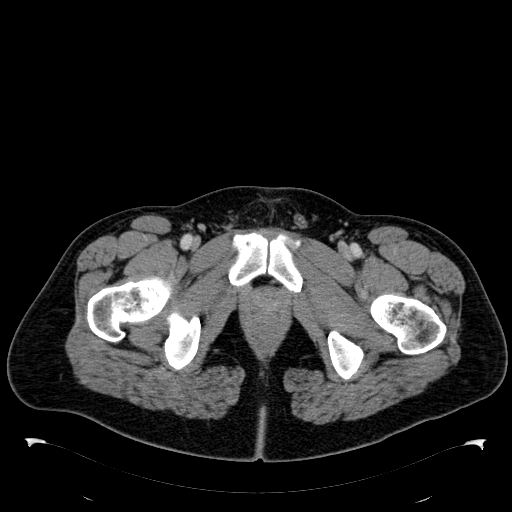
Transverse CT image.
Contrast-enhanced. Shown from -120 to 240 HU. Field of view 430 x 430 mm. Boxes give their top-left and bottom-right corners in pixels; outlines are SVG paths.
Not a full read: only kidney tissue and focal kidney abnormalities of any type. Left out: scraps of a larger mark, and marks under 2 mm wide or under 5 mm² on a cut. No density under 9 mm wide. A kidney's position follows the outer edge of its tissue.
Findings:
The slice lies below the level of the kidneys, by about 24 cm; no kidney tissue is cut.